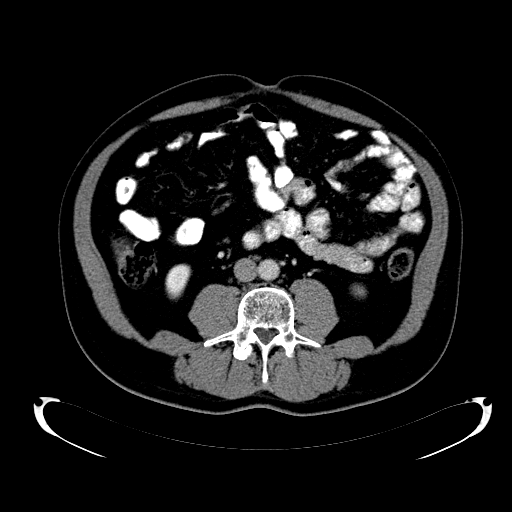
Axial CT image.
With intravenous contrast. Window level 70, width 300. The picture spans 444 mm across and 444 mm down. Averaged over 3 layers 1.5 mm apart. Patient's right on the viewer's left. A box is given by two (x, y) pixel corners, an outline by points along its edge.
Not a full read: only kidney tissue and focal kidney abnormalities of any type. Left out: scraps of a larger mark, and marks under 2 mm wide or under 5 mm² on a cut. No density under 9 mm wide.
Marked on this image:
Right kidney tissue: (164, 262)-(193, 301), cut through its lower pole. Left kidney (351, 283)-(368, 300); the slice crosses its lower pole.
No focal abnormality is recorded in either kidney on this cut.